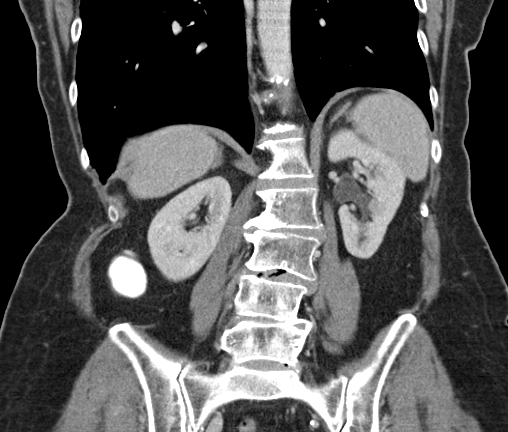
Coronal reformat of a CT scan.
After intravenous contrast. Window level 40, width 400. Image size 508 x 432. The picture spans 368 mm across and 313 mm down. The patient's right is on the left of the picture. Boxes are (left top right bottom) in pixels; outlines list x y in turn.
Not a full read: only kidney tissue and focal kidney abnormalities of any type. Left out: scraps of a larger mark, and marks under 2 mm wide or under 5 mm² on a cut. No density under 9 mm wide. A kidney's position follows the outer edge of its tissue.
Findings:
Right kidney tissue: (145 174 234 285). The left renal parenchyma is at (326 128 408 261).
No focal abnormality is marked in the left kidney on this image.